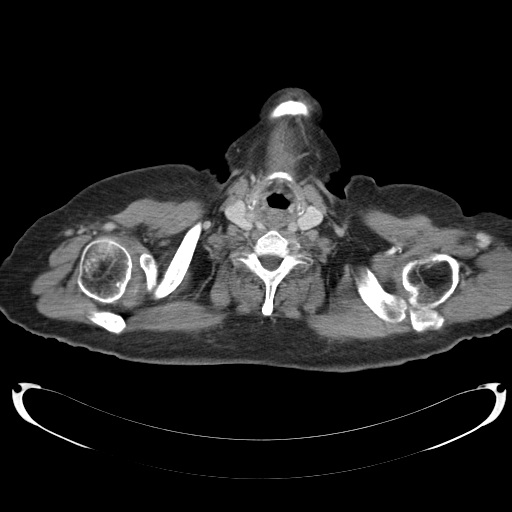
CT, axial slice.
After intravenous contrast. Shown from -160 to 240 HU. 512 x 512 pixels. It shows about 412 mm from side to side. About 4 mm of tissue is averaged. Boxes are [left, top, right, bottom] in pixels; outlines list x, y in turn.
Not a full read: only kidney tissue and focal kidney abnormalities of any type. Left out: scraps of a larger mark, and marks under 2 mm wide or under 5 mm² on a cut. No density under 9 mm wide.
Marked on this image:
The slice lies above the level of the kidneys, by roughly 26 cm; no kidney tissue is cut.